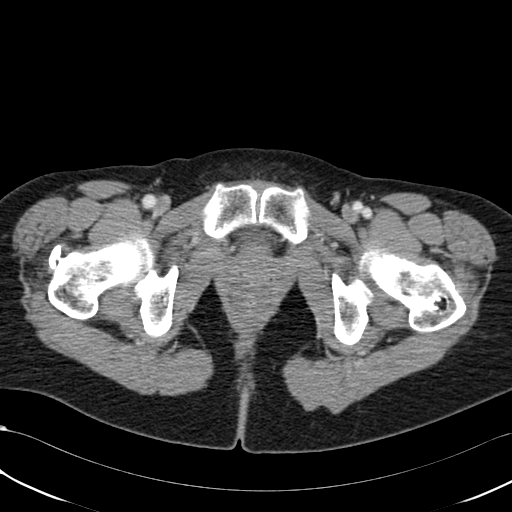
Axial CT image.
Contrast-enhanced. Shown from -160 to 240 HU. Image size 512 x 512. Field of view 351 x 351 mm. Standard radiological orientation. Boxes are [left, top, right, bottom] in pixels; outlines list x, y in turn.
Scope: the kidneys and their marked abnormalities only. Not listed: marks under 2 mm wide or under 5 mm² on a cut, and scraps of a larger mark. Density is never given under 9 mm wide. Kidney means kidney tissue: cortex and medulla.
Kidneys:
No kidney is on this slice, which lies about 20 cm below the level of the kidneys.